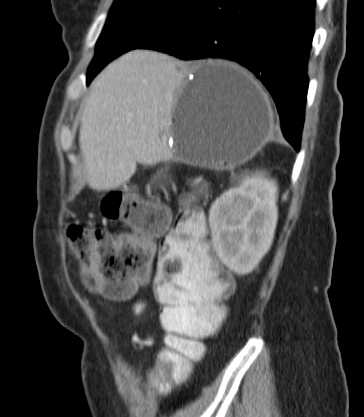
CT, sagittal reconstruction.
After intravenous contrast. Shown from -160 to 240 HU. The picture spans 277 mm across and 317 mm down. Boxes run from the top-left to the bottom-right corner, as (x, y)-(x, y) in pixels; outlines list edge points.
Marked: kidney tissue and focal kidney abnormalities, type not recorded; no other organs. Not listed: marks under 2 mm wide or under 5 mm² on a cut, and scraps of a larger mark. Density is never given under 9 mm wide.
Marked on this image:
Right kidney tissue: outline (254, 172) (265, 172) (274, 181) (276, 191) (275, 200) (278, 208) (278, 217) (274, 229) (272, 243) (263, 254) (258, 265) (247, 274) (234, 274) (223, 264) (214, 247) (214, 243) (210, 233) (209, 213) (210, 208) (215, 200) (235, 181) (242, 176).
No focal abnormality is marked in the right kidney on this image.